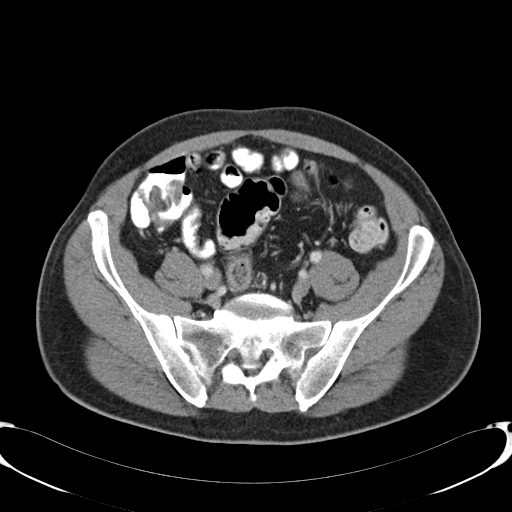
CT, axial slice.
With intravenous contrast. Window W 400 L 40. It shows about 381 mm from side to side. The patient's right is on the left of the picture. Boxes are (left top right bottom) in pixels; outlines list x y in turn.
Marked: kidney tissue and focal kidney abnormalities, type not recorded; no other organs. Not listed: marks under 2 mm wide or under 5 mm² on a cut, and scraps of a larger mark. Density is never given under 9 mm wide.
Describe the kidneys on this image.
The slice lies below the level of the kidneys, by about 10 cm; no kidney tissue is cut.